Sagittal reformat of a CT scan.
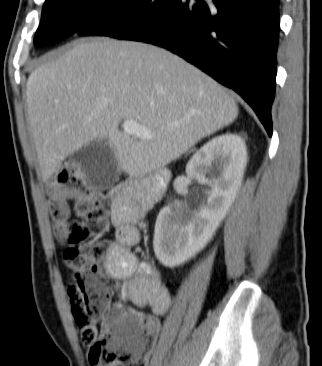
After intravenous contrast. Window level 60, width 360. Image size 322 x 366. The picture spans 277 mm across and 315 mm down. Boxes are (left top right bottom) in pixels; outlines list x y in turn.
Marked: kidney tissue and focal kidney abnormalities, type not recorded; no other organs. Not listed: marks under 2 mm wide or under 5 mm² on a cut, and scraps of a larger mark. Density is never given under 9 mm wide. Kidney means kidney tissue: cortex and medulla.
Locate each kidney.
Right kidney tissue: outline (226 132 233 132 241 135 247 147 247 165 239 193 236 196 230 210 217 229 213 238 202 250 188 262 181 266 174 268 163 266 156 258 153 247 154 230 157 216 161 209 169 203 169 208 171 209 169 213 172 216 180 216 182 212 186 211 182 210 183 207 187 210 197 211 201 204 206 201 206 192 208 188 197 180 191 179 187 176 186 167 195 153 198 152 201 156 206 155 200 150 208 141).
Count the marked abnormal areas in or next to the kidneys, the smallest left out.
Two.
The right kidney has an abnormality of 16 x 14 mm, anterior part, at (168 202 187 217); about 55 HU inside, similar to the adjacent parenchyma (60 HU).
Right renal abnormality, at (194 149 207 158); seen only at its margin on this cut.